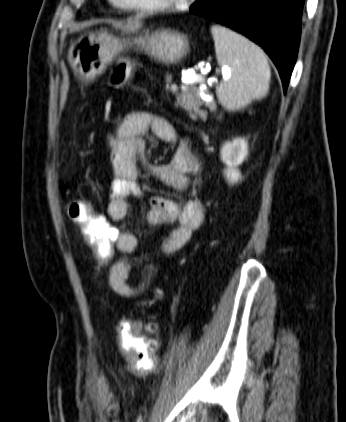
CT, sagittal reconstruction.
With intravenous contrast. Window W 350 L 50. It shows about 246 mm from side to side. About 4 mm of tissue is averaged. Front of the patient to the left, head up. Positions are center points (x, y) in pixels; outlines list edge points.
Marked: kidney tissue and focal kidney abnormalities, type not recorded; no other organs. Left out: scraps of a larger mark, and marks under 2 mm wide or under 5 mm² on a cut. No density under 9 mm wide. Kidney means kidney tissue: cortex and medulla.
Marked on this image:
Left kidney tissue: outline (236, 138) (246, 139) (246, 145) (249, 150) (249, 156) (237, 168) (237, 169) (239, 171) (240, 179) (230, 183) (224, 176) (224, 171) (228, 167) (222, 160) (222, 153) (224, 145) (232, 139).
No focal abnormality is marked in the left kidney on this image.